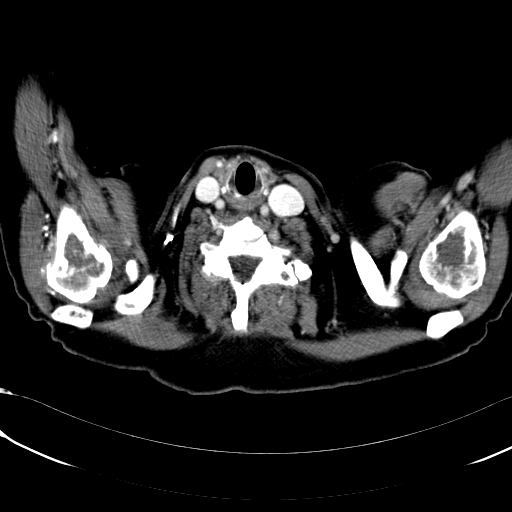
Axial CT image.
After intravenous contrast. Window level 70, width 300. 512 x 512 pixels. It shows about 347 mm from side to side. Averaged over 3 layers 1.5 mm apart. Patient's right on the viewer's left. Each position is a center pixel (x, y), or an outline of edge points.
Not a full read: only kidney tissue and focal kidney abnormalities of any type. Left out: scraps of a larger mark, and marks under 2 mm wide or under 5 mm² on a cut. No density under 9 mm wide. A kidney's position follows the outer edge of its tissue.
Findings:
This slice is about 24 cm above the level of the kidneys and shows no kidney.